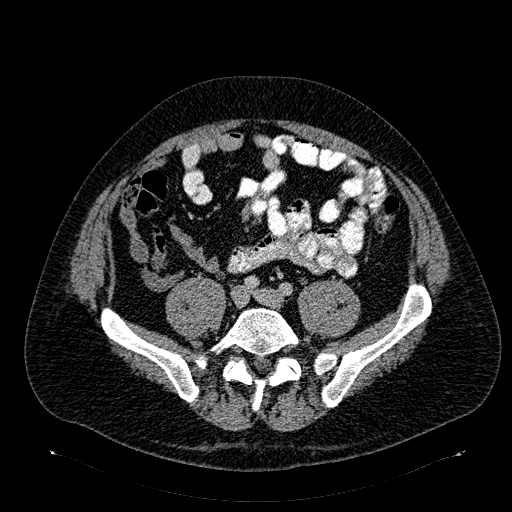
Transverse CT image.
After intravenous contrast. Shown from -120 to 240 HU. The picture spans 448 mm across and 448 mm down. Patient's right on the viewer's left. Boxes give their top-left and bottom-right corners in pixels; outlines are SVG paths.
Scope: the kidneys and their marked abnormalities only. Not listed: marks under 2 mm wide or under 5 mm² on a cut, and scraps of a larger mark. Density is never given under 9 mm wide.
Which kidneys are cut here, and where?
No kidney is on this slice, which lies roughly 7 cm below the level of the kidneys.
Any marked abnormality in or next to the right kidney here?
No.
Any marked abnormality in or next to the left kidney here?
No.